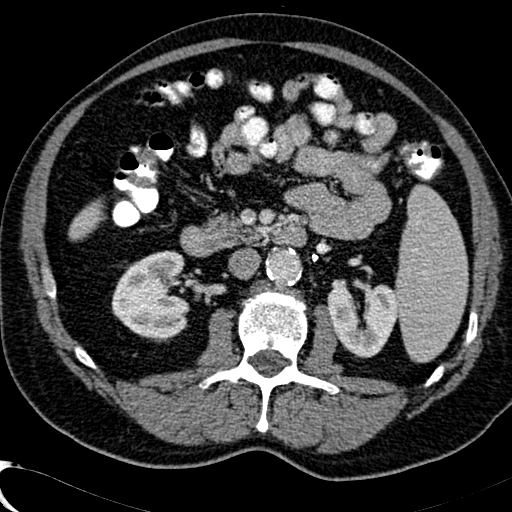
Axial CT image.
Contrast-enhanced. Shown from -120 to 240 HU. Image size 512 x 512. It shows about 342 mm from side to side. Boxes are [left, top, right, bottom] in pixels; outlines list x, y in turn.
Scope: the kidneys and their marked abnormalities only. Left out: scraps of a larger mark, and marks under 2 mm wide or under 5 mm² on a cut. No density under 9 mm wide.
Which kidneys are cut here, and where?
Right kidney tissue: [110, 249, 191, 340], cut through its interpolar region. Left kidney tissue: [326, 284, 400, 359], at the level of its interpolar region.
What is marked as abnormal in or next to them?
No focal abnormality is marked in either kidney on this image.